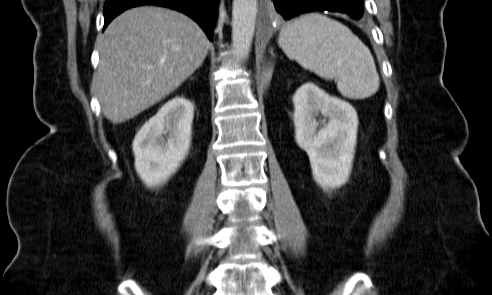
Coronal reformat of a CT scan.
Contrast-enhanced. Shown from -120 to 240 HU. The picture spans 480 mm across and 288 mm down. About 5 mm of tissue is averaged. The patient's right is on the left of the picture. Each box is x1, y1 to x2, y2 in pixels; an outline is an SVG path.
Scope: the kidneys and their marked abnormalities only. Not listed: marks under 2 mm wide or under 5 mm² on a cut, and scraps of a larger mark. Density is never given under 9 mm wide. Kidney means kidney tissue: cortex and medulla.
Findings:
Right kidney tissue: outline M177 97L185 98L193 105V118L191 122L189 147L186 155L176 169L163 181L156 186H152L148 184L139 175L136 163V154L133 150V141L135 139V136L139 133L142 127L150 119L154 117L159 112L160 109Z. Left kidney tissue: outline M307 83H312L321 88L329 96L350 104L357 114V138L354 147L353 160L351 162L350 175L347 180L337 189L328 190L320 185L313 173L312 163L308 153L297 142L296 128L293 118V113L295 110L294 98L295 94L301 86Z.
No lesion is recorded in either kidney on this cut.